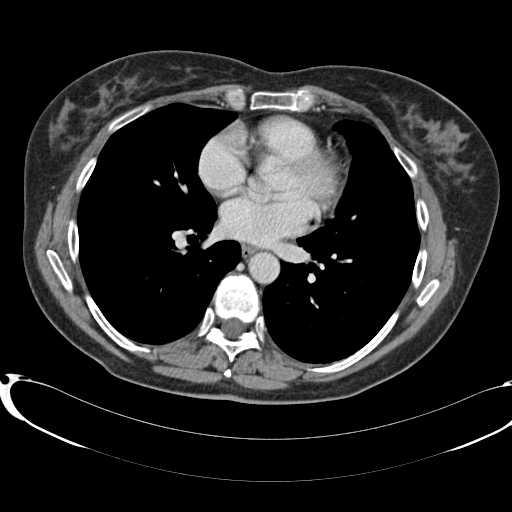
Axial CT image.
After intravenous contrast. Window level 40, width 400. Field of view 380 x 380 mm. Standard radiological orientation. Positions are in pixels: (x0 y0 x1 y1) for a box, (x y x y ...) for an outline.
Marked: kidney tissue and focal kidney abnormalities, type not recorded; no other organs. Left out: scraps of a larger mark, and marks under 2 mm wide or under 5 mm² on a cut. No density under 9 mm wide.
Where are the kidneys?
The slice lies above the level of the kidneys, by about 13 cm; no kidney tissue is cut.
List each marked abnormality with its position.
None.